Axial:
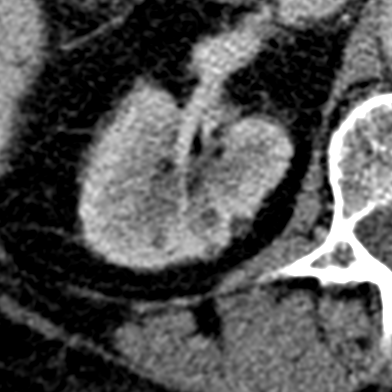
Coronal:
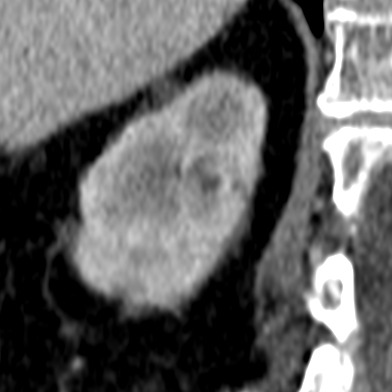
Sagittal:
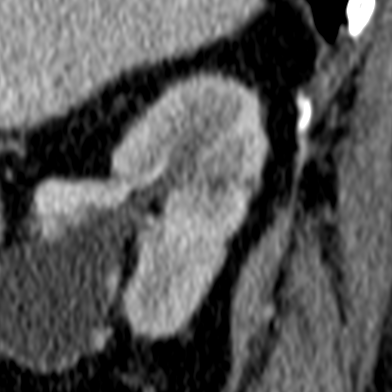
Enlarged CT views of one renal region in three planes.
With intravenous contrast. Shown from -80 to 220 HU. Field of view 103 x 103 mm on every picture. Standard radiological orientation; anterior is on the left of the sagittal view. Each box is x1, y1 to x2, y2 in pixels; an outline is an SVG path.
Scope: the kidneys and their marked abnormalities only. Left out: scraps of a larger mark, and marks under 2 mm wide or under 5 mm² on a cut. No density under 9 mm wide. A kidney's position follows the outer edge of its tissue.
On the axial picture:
Right kidney tissue: outline M138 77H149L153 84L158 89H164L168 93V99L180 108V116L174 125V134L168 143V152L165 155V169L180 181L184 179L193 181L198 177L202 164L208 160L211 142L217 133L227 123L239 117H260L270 123H278L282 133L288 137L291 143V161L288 167L282 171L275 187L266 193L254 216L234 215L230 219L229 242L225 246L221 247L219 243L211 242L202 250L204 257L167 264L158 270H136L132 267H123L114 261L101 257L100 253L85 241V223L82 219V173L88 161L91 144L97 139L101 126L107 117L113 114V108L122 99V93L129 89Z.
The right kidney has an abnormality of 0.6 x 0.5 cm, posteromedial part, at x1=200 y1=207 x2=225 y2=231.
Abnormality of the right kidney, posteromedial part, 0.5 x 0.4 cm, at x1=200 y1=240 x2=222 y2=260.
0.8 x 0.6 cm abnormality of the right kidney, posteromedial part, outline M233 215H250L254 219V229L244 239H230L229 221L230 218Z.
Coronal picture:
Right kidney tissue: outline M206 70L238 71L247 81L256 84L263 98L264 128L256 174L250 186L238 181L235 183L236 188L249 191L245 215L240 230L211 275L187 299L178 305H139L121 294L108 292L84 275L80 269L77 256L83 229L80 224L82 187L91 167L118 137L120 130L126 123L153 105L173 104L183 89L202 71Z.
- 1.1 x 1.0 cm abnormality of the right kidney, lateral part, outline M60 219H69L76 224L83 227L81 233L82 240L77 244L78 251L75 253H67L66 252L51 253L49 252V249L53 246L56 240V230L57 229L56 222Z.
- Abnormality of the right kidney, upper pole, 1.0 x 0.7 cm, outline M160 81L187 84L175 104L173 105H154L151 103L152 84L155 82Z.
- Right renal abnormality, medial part, at x1=197 y1=176 x2=224 y2=193.
- Abnormality of the right kidney, at x1=232 y1=179 x2=251 y2=192; seen only at its margin on this cut.
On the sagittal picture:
The right renal parenchyma is at x1=106 y1=66 x2=271 y2=351.
- Abnormality of the right kidney, at x1=205 y1=177 x2=229 y2=193.
- Right renal abnormality, at x1=242 y1=177 x2=259 y2=192; under 5 mm on this cut.
The abnormality at x1=200 y1=207 x2=225 y2=231 (axial), x1=197 y1=176 x2=224 y2=193 (coronal) and x1=205 y1=177 x2=229 y2=193 (sagittal) is one and the same: right kidney, posteromedial upper pole, axial size 0.6 x 0.5 cm.